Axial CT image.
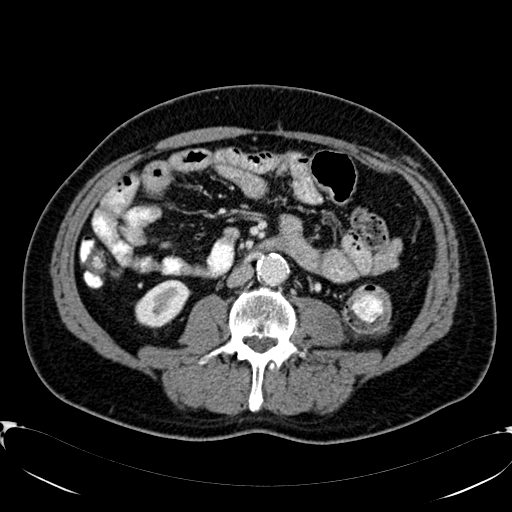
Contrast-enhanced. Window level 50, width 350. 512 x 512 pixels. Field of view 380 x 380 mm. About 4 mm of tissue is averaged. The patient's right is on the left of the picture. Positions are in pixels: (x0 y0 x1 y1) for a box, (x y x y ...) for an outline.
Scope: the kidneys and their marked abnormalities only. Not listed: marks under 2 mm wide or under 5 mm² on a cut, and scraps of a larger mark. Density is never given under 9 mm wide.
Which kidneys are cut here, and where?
Right kidney (134 279 190 328), at the level of its lower pole. The left kidney is not seen on this cut.
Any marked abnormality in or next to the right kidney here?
No. The right kidney shows no marked focal lesion here.
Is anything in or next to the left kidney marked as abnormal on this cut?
No.